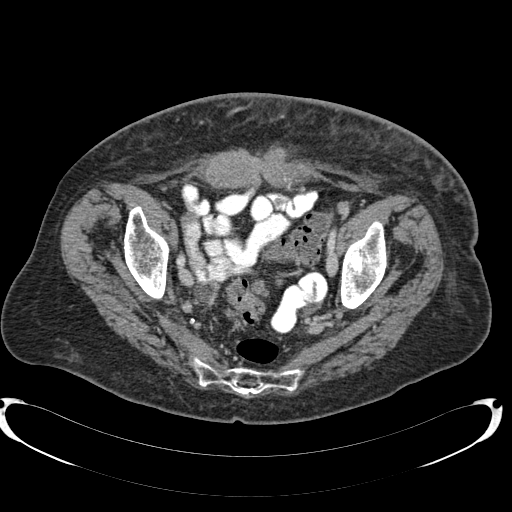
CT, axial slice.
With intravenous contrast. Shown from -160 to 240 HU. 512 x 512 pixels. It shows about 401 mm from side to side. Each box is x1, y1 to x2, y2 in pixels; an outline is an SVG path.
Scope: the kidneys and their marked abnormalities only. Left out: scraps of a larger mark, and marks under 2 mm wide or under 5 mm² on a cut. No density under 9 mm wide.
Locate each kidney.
No kidney is on this slice, which lies about 10 cm below the level of the kidneys.
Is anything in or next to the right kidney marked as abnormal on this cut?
No.
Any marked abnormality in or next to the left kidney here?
No.